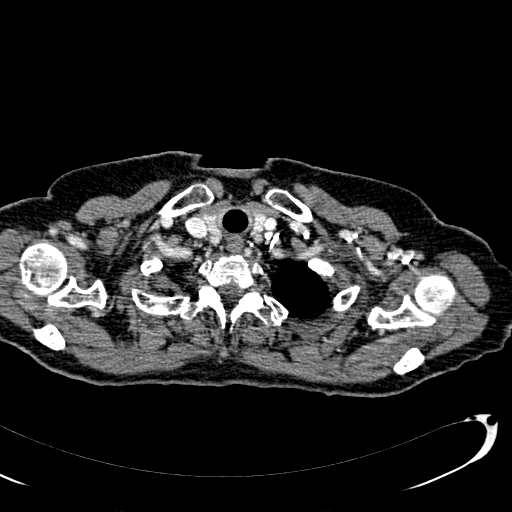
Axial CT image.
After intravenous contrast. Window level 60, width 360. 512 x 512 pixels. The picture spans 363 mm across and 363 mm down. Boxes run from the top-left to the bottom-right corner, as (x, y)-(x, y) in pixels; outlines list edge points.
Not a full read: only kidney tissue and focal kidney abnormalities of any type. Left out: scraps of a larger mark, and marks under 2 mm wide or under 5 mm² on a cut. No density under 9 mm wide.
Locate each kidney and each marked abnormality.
No kidney is on this slice, which lies roughly 25 cm above the level of the kidneys.